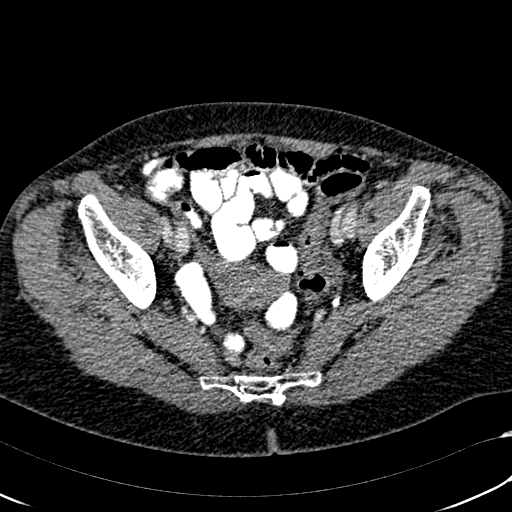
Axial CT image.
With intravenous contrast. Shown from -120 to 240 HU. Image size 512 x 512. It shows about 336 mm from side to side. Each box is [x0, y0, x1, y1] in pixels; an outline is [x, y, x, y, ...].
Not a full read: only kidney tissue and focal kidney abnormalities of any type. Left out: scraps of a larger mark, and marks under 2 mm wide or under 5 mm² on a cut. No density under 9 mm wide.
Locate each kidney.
No kidney is on this slice, which lies roughly 12 cm below the level of the kidneys.
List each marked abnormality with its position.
None.